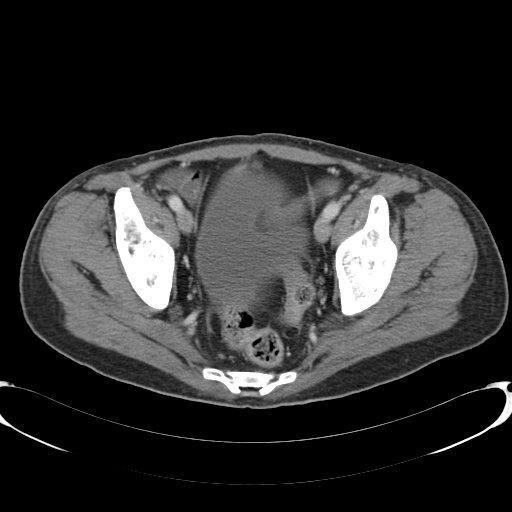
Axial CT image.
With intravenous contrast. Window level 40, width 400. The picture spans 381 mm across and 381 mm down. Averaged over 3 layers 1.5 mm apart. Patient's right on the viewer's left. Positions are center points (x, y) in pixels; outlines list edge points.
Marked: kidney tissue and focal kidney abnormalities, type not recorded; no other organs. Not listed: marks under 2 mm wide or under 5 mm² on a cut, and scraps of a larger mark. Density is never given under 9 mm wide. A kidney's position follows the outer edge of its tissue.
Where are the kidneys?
No kidney is on this slice, which lies roughly 15 cm below the level of the kidneys.
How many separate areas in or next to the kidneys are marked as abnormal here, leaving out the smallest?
None.